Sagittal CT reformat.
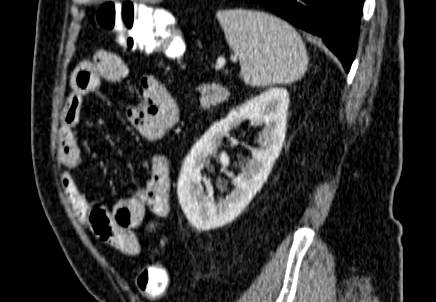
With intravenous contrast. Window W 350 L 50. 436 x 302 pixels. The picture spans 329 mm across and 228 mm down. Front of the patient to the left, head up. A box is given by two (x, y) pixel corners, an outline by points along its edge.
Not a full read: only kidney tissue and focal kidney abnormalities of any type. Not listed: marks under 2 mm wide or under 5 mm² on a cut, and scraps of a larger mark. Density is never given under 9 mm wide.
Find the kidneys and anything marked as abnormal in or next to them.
Left kidney tissue: in two parts, outline (269, 88) (285, 88) (288, 92) (289, 115) (288, 123) (286, 125) (284, 147) (281, 150) (281, 153) (277, 158) (276, 163) (272, 168) (272, 171) (268, 176) (268, 179) (250, 201) (248, 206) (231, 223) (218, 229) (197, 231) (188, 221) (187, 216) (184, 214) (183, 208) (179, 203) (179, 198) (177, 195) (177, 183) (179, 180) (179, 175) (181, 168) (183, 166) (184, 159) (196, 141) (208, 130) (213, 123) (222, 119) (230, 111) (244, 103) (246, 100) (259, 95) (261, 92) and (217, 151)-(231, 168).
No focal abnormality is recorded in the left kidney on this cut.